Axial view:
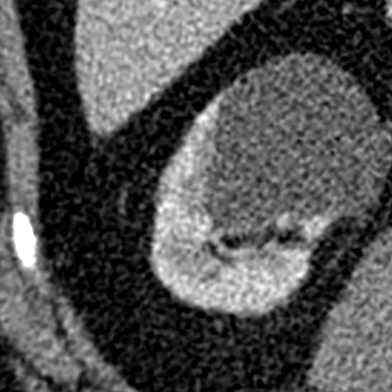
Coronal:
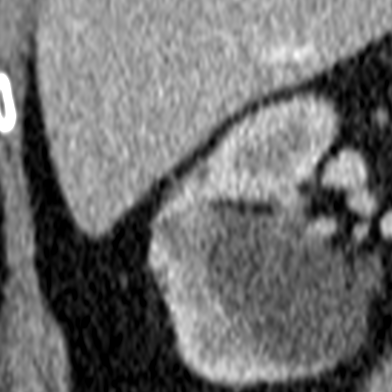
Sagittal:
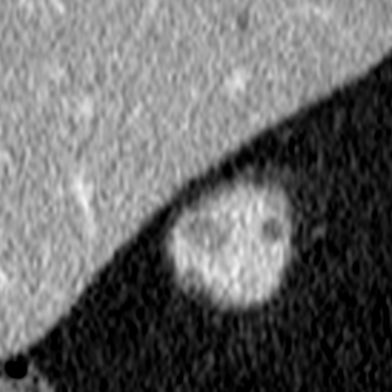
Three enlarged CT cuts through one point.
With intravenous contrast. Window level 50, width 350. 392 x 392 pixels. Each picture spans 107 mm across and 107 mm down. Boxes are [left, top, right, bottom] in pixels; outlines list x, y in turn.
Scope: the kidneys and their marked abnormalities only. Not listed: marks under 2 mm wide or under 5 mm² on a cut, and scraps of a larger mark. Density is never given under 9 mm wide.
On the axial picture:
Right kidney tissue: outline [218, 99, 221, 102, 217, 110, 217, 124, 214, 130, 214, 152, 208, 165, 211, 173, 211, 198, 214, 207, 227, 220, 239, 225, 240, 231, 216, 237, 205, 248, 205, 255, 207, 257, 238, 257, 241, 254, 292, 254, 305, 249, 305, 265, 302, 274, 288, 297, 275, 309, 253, 317, 237, 317, 204, 306, 191, 297, 180, 294, 171, 288, 157, 272, 151, 274, 154, 215, 157, 206, 171, 194, 171, 191, 163, 185, 165, 175, 174, 157, 187, 142, 197, 120, 208, 109, 208, 106].
| Finding | Site and notes | Size | Density | Location |
|---|---|---|---|---|
| focal lesion, right kidney | anterolateral part | 6 x 4 mm | - | [152, 184, 173, 207] |
| focal lesion, right kidney | anteromedial part | 52 x 44 mm | about 10 HU inside, near water density, lower than the kidney tissue beside it (about 95 HU) | outline [298, 54, 307, 54, 334, 62, 360, 84, 363, 92, 374, 103, 374, 118, 377, 121, 377, 150, 360, 187, 342, 205, 331, 211, 305, 214, 302, 217, 292, 217, 288, 214, 278, 220, 271, 228, 249, 231, 226, 220, 214, 208, 211, 199, 211, 174, 208, 164, 214, 151, 217, 109, 234, 83, 247, 76, 258, 65, 264, 65, 274, 60, 287, 59] |
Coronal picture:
Right kidney tissue: outline [289, 98, 304, 98, 318, 102, 325, 108, 332, 122, 331, 136, 322, 156, 309, 171, 302, 184, 301, 214, 307, 216, 310, 222, 307, 224, 287, 224, 279, 221, 283, 215, 280, 213, 250, 208, 230, 219, 201, 243, 200, 260, 214, 285, 214, 291, 224, 299, 227, 315, 280, 364, 285, 366, 303, 364, 311, 366, 312, 371, 303, 376, 263, 382, 251, 388, 232, 388, 190, 364, 174, 343, 174, 324, 166, 304, 166, 296, 170, 291, 171, 284, 165, 273, 156, 272, 151, 266, 151, 239, 159, 214, 167, 202, 174, 201, 179, 197, 186, 178, 207, 178, 210, 176, 211, 170, 207, 159, 229, 130, 251, 115].
| Finding | Site and notes | Size | Density | Location |
|---|---|---|---|---|
| focal lesion, right kidney | - | 6 x 4 mm | - | [152, 270, 173, 296] |
| focal lesion, right kidney | lateral part | 6 x 5 mm | - | [164, 178, 186, 203] |
| focal lesion, right kidney | lateral part | 6 x 4 mm | - | [191, 162, 214, 181] |
| focal lesion, right kidney | medial part | 52 x 36 mm | - | outline [239, 212, 274, 212, 278, 214, 279, 220, 285, 223, 310, 224, 317, 233, 330, 242, 348, 263, 352, 276, 371, 313, 367, 334, 356, 353, 349, 359, 323, 362, 314, 366, 280, 365, 226, 315, 223, 298, 214, 292, 214, 286, 201, 266, 201, 242] |
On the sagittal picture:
Right kidney tissue: outline [247, 184, 258, 186, 268, 194, 277, 197, 282, 205, 284, 223, 268, 223, 263, 228, 264, 236, 273, 242, 286, 237, 287, 250, 282, 271, 271, 292, 254, 303, 241, 300, 232, 301, 223, 296, 209, 298, 201, 292, 203, 275, 198, 272, 184, 272, 178, 267, 175, 257, 177, 230, 194, 211, 227, 198, 235, 189].
| Finding | Site and notes | Size | Density | Location |
|---|---|---|---|---|
| focal lesion, right kidney | anterior lower pole | 7 x 5 mm | - | [180, 270, 206, 292] |
| focal lesion, right kidney | posterior part | 6 x 6 mm | - | [261, 221, 284, 244] |
| focal lesion, right kidney | only its edge is cut here | - | - | [285, 211, 302, 225] |
Axial [152, 184, 173, 207], coronal [152, 270, 173, 296] and sagittal [180, 270, 206, 292] show the same focal lesion: right kidney, anterolateral lower pole, 5 mm wide, 6 mm deep and 6 mm tall on these cuts.